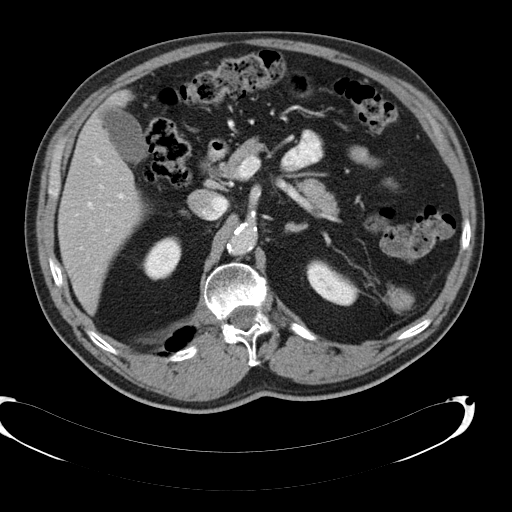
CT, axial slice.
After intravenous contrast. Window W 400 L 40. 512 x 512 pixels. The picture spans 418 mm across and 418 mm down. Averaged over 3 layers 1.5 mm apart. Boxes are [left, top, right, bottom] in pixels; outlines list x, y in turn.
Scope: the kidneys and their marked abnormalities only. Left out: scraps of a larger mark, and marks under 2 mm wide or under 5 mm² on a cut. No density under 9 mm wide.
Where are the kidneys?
Right kidney [143, 237, 182, 280], cut through its upper pole. The left renal parenchyma is at [305, 259, 358, 308], cut through its upper pole.
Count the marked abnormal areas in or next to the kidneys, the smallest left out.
None.
No abnormality is recorded in either kidney on this cut.